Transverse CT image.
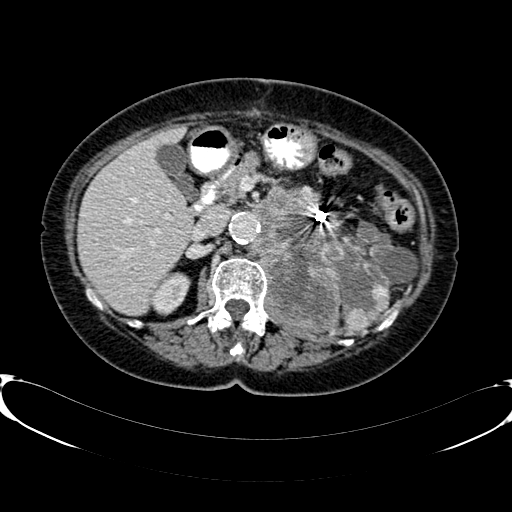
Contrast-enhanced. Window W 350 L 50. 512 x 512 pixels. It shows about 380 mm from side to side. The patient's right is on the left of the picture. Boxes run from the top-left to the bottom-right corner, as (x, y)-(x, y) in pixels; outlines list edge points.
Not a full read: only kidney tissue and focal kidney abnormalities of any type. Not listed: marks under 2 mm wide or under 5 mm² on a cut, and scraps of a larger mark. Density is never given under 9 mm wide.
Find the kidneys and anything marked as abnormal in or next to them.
Right kidney tissue: outline (177, 274) (182, 274) (189, 279) (189, 288) (187, 289) (185, 298) (183, 299) (181, 305) (177, 309) (173, 310) (170, 314) (160, 314) (155, 309) (154, 300) (156, 292) (167, 279), at the level of its upper pole. No left kidney on this image.
No focal abnormality is marked in the right kidney on this image.